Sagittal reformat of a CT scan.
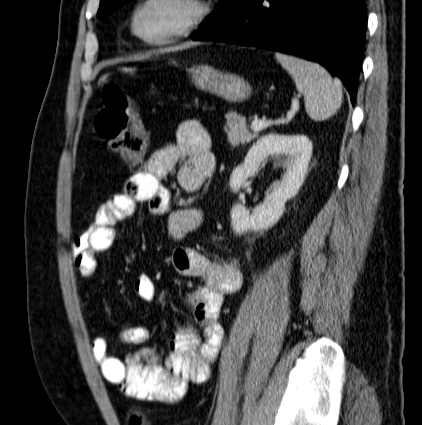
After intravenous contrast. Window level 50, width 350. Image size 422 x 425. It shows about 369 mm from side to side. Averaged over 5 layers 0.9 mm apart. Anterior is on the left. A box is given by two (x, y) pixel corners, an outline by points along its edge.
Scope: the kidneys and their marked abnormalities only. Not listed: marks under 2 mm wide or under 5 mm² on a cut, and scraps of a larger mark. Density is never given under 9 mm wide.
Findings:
The left renal parenchyma is at (229, 132)-(314, 236).
No focal lesion is recorded in the left kidney on this cut.